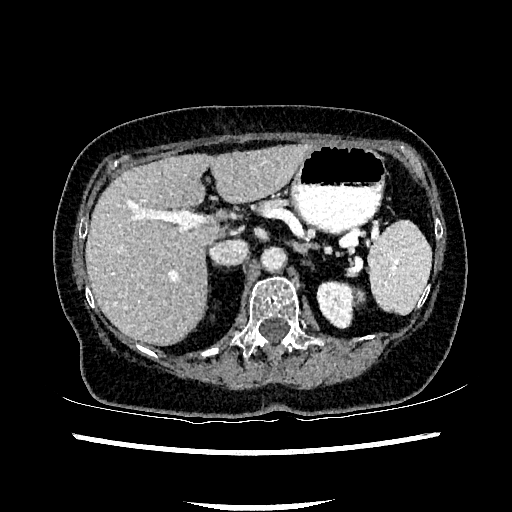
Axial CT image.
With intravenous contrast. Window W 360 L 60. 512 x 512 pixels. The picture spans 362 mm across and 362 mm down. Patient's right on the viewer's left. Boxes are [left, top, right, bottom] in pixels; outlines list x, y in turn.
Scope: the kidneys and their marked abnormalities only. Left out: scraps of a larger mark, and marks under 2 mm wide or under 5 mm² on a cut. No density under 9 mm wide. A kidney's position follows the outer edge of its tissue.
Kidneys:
The right kidney ends at about this level. The left renal parenchyma is at [315, 280, 353, 329], cut through its upper third.
No focal lesion is recorded in the left kidney on this cut.